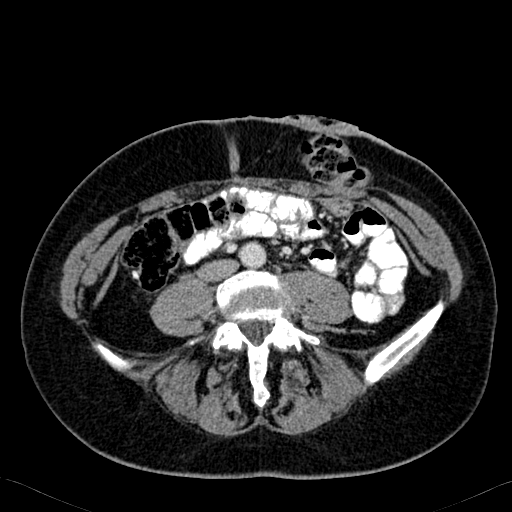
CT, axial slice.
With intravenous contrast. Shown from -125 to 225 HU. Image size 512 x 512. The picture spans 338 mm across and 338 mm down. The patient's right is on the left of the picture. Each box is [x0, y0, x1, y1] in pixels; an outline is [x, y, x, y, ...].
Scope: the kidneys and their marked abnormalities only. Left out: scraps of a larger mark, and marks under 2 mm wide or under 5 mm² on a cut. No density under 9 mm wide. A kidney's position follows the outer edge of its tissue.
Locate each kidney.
This slice is less than 3 cm below the level of the kidneys and shows no kidney.
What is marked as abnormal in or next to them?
None.